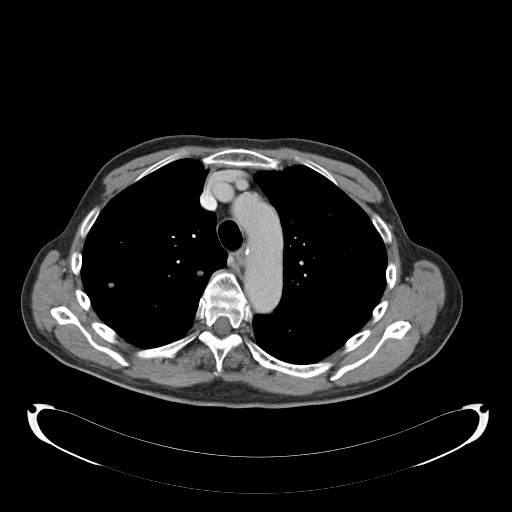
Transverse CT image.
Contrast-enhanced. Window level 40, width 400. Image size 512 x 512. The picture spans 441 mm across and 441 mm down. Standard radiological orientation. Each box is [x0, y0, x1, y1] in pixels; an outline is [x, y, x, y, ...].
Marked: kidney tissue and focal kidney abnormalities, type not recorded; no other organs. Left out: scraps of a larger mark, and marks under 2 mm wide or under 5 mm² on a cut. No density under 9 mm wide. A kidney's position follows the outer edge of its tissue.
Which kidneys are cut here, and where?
The slice lies above the level of the kidneys, by about 18 cm; no kidney tissue is cut.
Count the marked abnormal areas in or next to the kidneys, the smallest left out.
None.